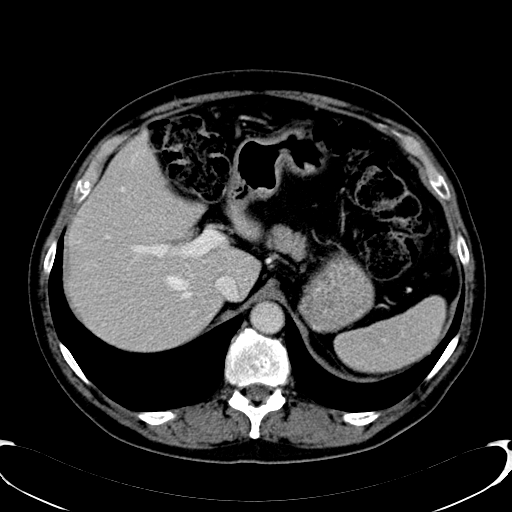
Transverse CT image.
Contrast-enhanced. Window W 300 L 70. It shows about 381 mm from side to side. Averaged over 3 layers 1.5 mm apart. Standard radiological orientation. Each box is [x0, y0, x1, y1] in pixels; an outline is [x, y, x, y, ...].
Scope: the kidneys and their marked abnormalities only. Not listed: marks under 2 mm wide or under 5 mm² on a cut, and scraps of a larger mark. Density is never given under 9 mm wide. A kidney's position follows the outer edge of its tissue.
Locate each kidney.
The slice lies above the level of the kidneys, by about 3 cm; no kidney tissue is cut.
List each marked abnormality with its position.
None.